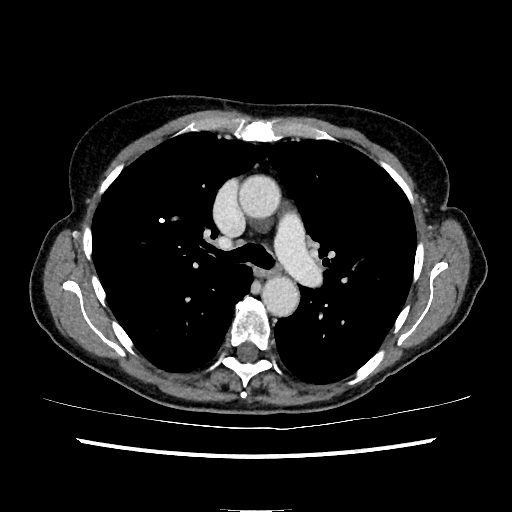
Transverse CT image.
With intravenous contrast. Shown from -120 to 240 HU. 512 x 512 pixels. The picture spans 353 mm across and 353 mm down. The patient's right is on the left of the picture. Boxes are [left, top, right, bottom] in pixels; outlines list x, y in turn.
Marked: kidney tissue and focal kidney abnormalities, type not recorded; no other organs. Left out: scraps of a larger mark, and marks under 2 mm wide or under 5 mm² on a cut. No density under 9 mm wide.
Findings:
No kidney is on this slice, which lies about 16 cm above the level of the kidneys.